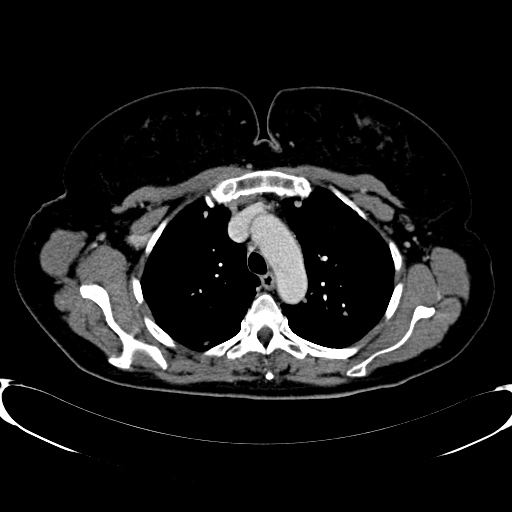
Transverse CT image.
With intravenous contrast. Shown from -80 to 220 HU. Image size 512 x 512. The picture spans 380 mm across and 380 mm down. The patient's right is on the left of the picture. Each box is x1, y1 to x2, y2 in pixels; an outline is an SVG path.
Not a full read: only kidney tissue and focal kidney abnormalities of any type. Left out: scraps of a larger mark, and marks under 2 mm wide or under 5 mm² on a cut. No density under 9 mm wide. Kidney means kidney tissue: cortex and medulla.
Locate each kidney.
No kidney is on this slice, which lies roughly 15 cm above the level of the kidneys.
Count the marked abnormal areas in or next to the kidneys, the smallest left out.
None.